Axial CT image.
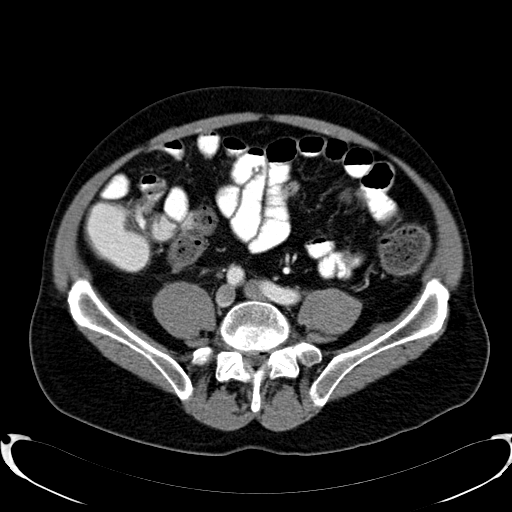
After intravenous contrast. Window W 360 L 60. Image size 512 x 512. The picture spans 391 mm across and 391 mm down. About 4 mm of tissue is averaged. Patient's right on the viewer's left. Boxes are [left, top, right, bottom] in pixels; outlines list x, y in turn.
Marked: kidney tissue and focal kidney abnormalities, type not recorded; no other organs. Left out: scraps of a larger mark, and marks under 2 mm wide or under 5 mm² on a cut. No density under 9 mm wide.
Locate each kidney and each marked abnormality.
This slice is roughly 4 cm below the level of the kidney and shows no kidney.